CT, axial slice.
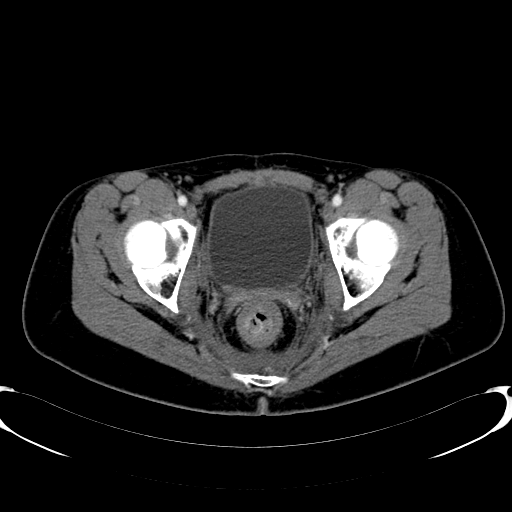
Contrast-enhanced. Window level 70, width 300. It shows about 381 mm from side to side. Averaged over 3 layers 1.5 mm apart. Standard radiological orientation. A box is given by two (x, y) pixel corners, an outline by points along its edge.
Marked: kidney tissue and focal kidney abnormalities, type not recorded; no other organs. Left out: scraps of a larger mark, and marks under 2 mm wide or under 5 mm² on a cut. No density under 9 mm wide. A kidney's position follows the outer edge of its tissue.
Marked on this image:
This slice is roughly 14 cm below the level of the kidneys and shows no kidney.